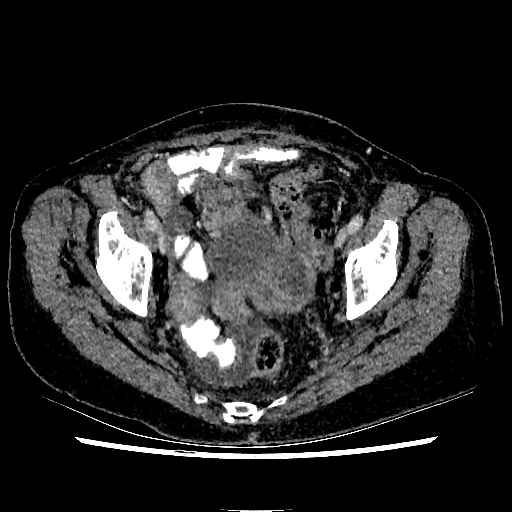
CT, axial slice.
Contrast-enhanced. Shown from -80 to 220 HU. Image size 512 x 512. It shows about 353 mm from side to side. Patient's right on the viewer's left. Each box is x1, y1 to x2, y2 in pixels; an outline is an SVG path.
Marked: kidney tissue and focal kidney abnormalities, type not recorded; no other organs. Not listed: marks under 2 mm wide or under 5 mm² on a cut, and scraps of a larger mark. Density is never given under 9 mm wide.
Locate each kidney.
The slice lies below the level of the kidneys, by roughly 12 cm; no kidney tissue is cut.
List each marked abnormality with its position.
None.